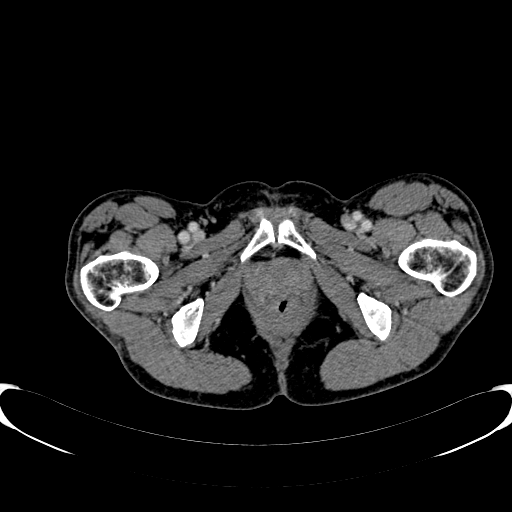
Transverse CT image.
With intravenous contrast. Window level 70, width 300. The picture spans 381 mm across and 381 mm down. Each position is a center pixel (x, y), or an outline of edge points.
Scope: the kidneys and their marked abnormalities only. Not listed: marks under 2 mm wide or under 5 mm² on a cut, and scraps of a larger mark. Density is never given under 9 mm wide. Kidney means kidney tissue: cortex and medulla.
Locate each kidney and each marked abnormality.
This slice is about 16 cm below the level of the kidneys and shows no kidney.